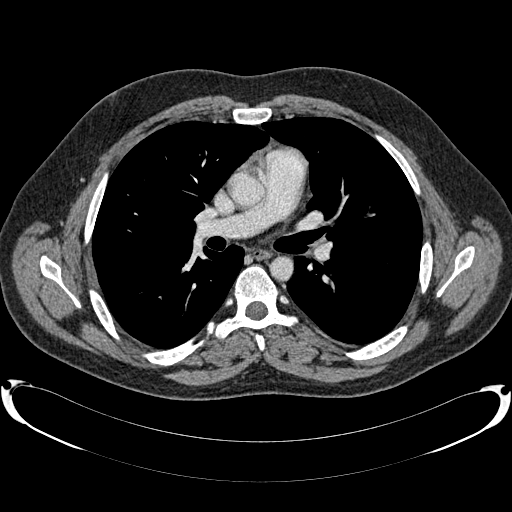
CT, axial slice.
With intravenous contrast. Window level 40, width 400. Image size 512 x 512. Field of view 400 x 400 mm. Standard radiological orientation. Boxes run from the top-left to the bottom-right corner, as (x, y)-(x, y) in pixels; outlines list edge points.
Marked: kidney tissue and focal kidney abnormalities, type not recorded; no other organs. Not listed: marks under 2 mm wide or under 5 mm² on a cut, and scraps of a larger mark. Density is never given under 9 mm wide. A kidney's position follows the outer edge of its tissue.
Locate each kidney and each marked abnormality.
This slice is roughly 17 cm above the level of the kidneys and shows no kidney.